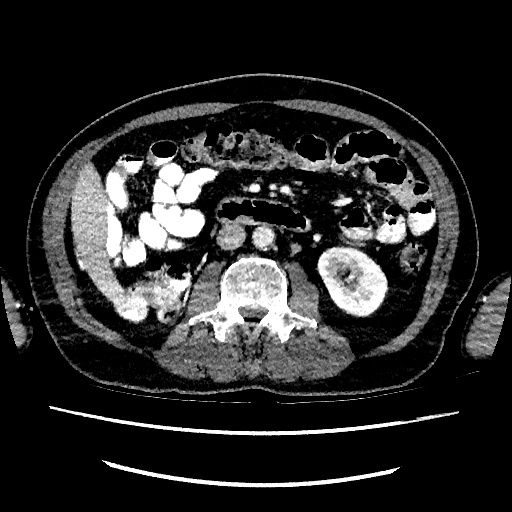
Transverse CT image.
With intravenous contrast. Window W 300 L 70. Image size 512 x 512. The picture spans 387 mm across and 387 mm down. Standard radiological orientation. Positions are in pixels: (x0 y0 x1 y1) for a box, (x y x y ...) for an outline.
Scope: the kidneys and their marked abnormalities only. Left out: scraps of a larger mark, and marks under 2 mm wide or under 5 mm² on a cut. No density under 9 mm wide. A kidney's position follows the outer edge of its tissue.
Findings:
The right kidney is not seen on this cut. Left kidney tissue: outline (339 246 352 247 353 249 363 251 380 266 382 272 385 275 386 291 384 299 382 300 380 306 372 314 365 316 349 314 348 312 344 311 342 308 337 306 335 301 329 295 328 289 325 286 324 281 319 273 318 261 320 255 325 250 330 249 331 247); the slice crosses its lower pole.
The left kidney shows no marked lesion here.